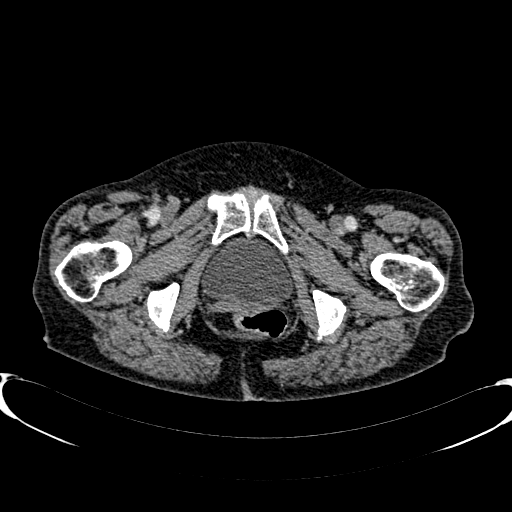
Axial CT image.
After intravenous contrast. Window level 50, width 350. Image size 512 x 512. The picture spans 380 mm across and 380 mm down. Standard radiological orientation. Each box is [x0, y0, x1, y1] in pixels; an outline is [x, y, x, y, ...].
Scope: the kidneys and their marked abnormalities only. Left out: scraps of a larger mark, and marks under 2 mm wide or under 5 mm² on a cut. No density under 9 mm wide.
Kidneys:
No kidney is on this slice, which lies about 16 cm below the level of the kidney.